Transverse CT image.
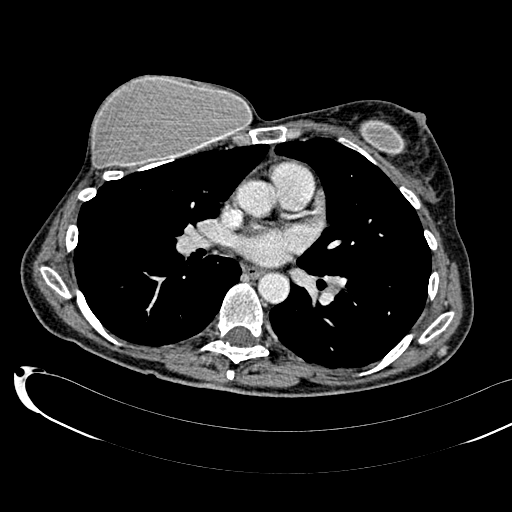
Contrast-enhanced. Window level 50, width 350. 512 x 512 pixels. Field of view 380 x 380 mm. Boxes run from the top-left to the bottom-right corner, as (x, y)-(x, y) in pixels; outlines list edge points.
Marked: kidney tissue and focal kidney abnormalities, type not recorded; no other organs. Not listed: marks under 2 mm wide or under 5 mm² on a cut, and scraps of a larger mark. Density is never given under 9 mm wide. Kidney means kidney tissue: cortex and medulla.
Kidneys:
The slice lies above the level of the kidneys, by about 11 cm; no kidney tissue is cut.